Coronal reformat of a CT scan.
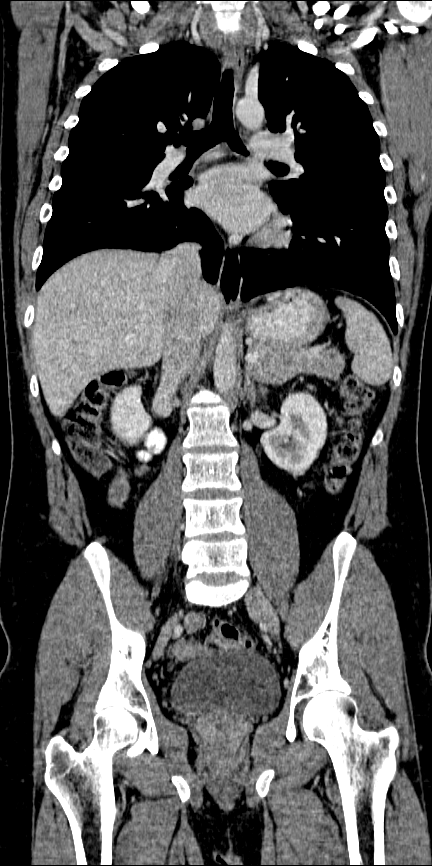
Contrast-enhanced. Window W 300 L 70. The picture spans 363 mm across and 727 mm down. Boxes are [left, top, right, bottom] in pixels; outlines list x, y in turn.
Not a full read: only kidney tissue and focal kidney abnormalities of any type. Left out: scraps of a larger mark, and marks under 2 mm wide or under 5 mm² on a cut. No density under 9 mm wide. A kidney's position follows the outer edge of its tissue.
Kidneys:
The right renal parenchyma is at [110, 384, 151, 447]. The left renal parenchyma is at [260, 393, 328, 477].
No focal lesion is recorded in either kidney on this cut.